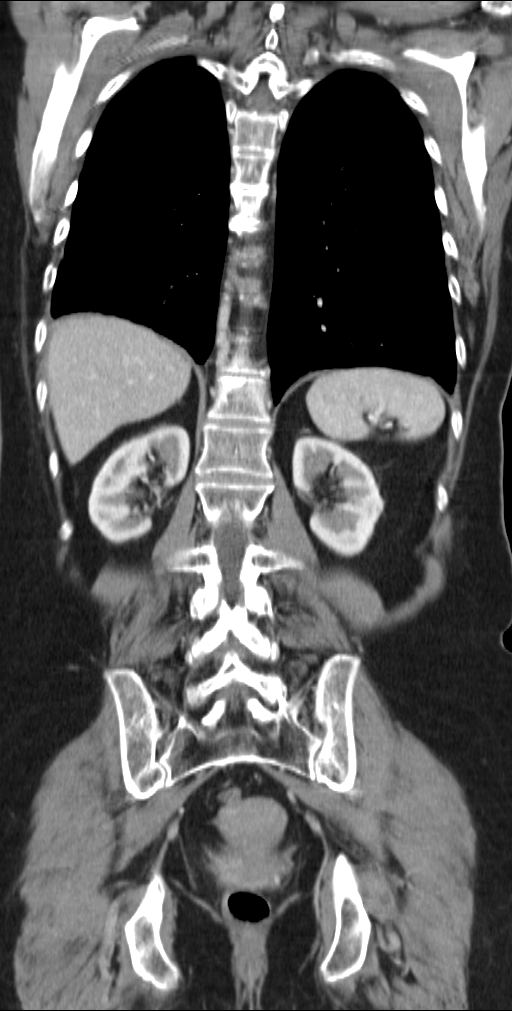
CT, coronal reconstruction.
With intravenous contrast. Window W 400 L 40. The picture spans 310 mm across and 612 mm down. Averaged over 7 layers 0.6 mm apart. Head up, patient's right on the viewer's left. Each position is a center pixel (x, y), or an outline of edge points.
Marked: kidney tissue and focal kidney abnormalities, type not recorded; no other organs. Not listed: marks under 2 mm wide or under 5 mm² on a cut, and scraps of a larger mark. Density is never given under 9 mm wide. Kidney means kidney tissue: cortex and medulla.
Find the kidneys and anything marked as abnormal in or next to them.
Right kidney tissue: outline (163, 424) (177, 424) (186, 429) (187, 431) (190, 447) (187, 472) (182, 480) (175, 484) (168, 483) (165, 477) (166, 465) (161, 459) (159, 451) (157, 449) (152, 449) (145, 457) (147, 459) (146, 465) (139, 470) (141, 473) (132, 482) (133, 489) (130, 495) (131, 506) (133, 507) (136, 514) (134, 516) (142, 519) (149, 518) (150, 527) (146, 532) (139, 536) (132, 537) (127, 541) (110, 540) (96, 527) (89, 514) (88, 500) (95, 479) (110, 459) (110, 457) (118, 451) (124, 443) (137, 438) (141, 438) (145, 436) (150, 430). Left kidney tissue: outline (304, 434) (313, 434) (328, 441) (332, 441) (349, 453) (359, 458) (369, 469) (372, 477) (378, 486) (379, 494) (383, 500) (384, 507) (383, 510) (378, 512) (379, 516) (366, 541) (364, 548) (357, 553) (344, 553) (331, 548) (321, 540) (311, 528) (310, 521) (315, 514) (325, 514) (329, 511) (337, 510) (339, 508) (343, 499) (342, 484) (336, 467) (333, 464) (331, 464) (326, 470) (320, 472) (312, 486) (312, 490) (309, 493) (300, 493) (296, 489) (293, 481) (293, 457) (298, 440).
Left renal focal lesion, at center (379, 511); only its edge is cut here.
The right kidney shows no marked focal lesion here.